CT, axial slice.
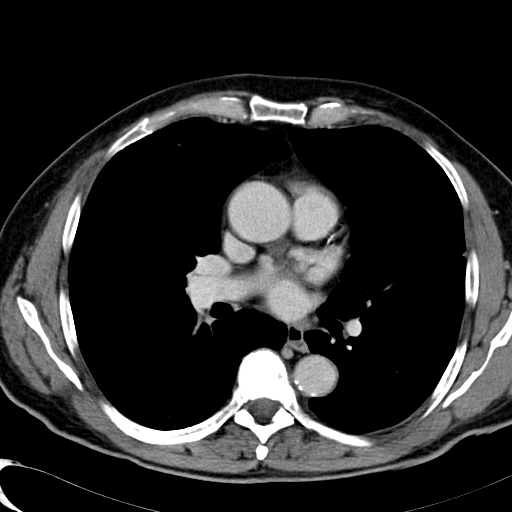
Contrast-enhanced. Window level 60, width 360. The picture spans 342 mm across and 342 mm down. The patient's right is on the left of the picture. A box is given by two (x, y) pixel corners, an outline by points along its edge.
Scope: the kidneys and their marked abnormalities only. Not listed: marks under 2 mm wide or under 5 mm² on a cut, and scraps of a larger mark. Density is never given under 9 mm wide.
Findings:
No kidney is on this slice, which lies roughly 14 cm above the level of the kidneys.